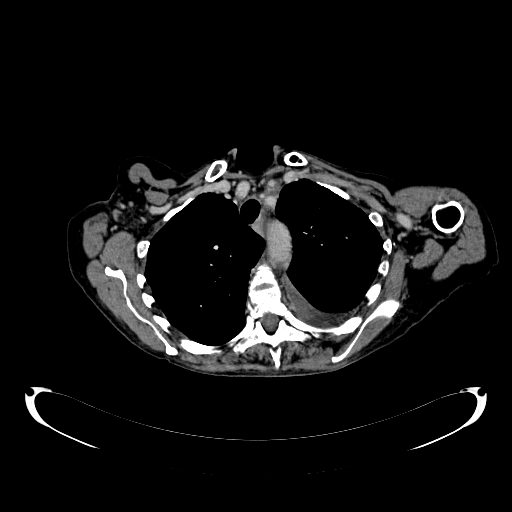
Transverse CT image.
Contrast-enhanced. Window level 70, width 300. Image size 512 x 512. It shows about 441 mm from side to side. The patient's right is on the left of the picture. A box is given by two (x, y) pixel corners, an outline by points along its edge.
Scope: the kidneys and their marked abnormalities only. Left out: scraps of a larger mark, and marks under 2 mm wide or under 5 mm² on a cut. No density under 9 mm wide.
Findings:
The slice lies above the level of the kidneys, by roughly 18 cm; no kidney tissue is cut.